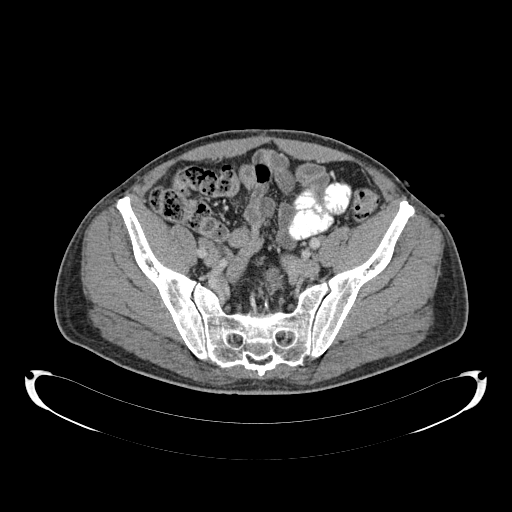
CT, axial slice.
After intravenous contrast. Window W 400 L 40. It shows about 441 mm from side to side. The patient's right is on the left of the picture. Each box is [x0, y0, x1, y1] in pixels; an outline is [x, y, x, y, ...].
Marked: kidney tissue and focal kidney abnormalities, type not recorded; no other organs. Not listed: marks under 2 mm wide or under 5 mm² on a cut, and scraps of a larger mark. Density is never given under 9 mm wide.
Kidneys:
The slice lies below the level of the kidneys, by about 8 cm; no kidney tissue is cut.